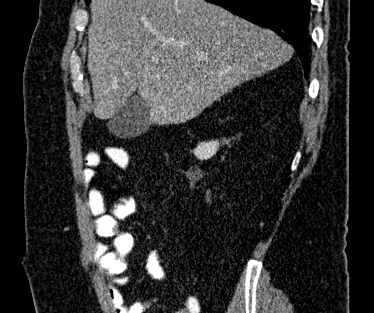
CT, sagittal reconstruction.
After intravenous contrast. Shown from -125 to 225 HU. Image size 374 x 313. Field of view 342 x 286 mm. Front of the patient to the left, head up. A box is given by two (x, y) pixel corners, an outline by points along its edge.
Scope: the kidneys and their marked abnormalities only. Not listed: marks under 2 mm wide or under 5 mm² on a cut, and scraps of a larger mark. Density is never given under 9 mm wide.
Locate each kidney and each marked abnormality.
The right renal parenchyma is at (193, 138)-(222, 161).
The right kidney shows no marked focal abnormality here.